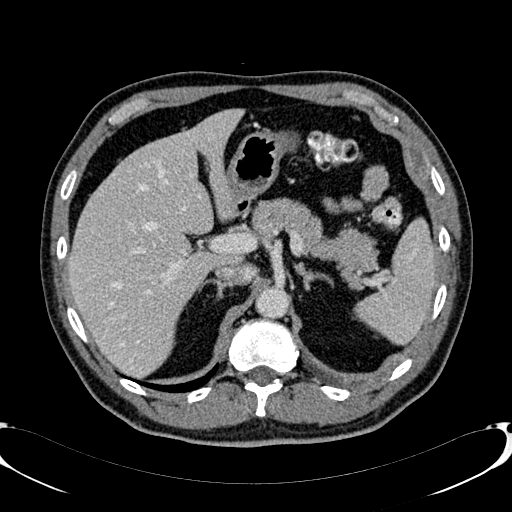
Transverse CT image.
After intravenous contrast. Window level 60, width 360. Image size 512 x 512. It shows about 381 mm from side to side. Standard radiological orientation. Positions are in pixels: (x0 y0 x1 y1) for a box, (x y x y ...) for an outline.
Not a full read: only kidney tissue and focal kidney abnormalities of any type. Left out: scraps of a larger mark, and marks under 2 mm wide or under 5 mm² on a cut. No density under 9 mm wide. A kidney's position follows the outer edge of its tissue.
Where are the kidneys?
This slice is less than 3 cm above the level of the kidneys and shows no kidney.
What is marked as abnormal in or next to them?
None.